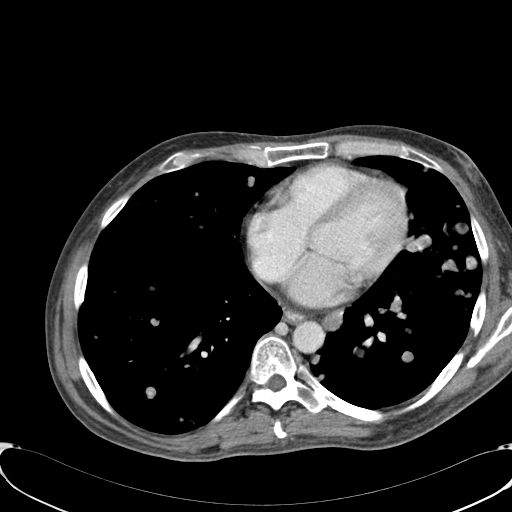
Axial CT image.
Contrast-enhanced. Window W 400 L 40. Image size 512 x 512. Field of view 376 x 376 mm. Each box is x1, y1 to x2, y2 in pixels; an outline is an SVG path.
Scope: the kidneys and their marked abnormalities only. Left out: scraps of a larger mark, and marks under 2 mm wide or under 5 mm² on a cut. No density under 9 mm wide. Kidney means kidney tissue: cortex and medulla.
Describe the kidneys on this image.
The slice lies above the level of the kidneys, by roughly 11 cm; no kidney tissue is cut.